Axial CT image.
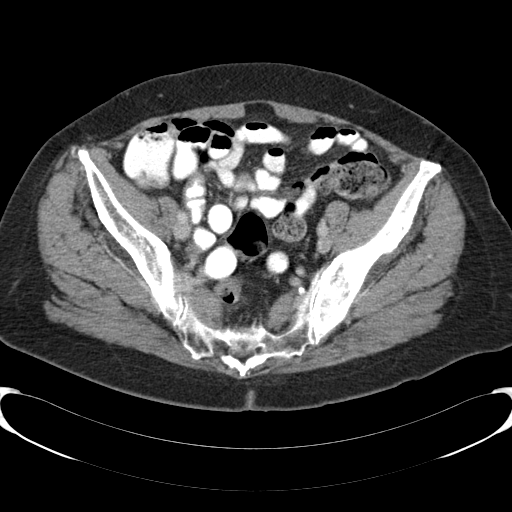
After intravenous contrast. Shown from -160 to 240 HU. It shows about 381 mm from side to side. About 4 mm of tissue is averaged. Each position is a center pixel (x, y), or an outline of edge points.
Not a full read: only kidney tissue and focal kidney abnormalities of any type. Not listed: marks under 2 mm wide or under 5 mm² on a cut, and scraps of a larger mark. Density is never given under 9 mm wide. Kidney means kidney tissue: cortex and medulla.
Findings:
This slice is about 7 cm below the level of the kidneys and shows no kidney.